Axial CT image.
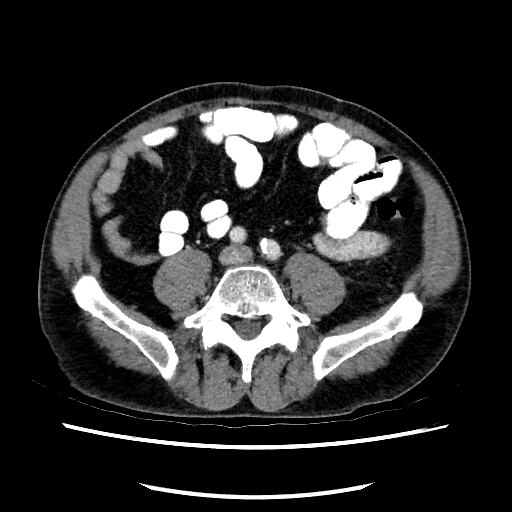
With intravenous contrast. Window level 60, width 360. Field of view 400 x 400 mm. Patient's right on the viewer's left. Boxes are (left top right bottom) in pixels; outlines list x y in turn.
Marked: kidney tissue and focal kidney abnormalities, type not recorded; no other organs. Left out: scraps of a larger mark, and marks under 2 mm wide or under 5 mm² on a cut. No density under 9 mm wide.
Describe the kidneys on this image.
No kidney is on this slice, which lies about 5 cm below the level of the kidneys.